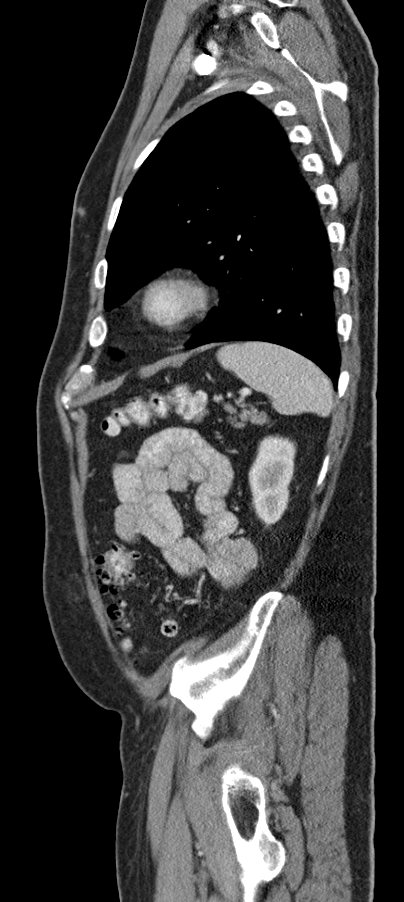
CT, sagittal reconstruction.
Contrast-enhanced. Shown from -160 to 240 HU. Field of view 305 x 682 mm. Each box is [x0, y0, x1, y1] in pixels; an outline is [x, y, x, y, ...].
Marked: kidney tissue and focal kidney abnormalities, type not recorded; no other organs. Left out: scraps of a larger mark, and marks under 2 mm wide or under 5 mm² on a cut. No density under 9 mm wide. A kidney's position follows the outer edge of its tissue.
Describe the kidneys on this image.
Left kidney tissue: [247, 435, 297, 527].
No focal abnormality is marked in the left kidney on this image.